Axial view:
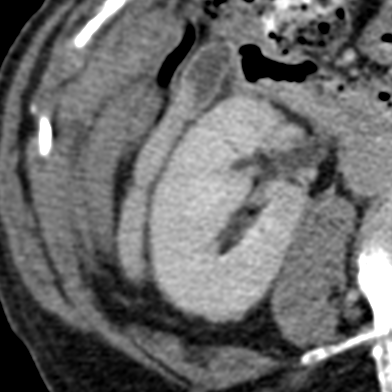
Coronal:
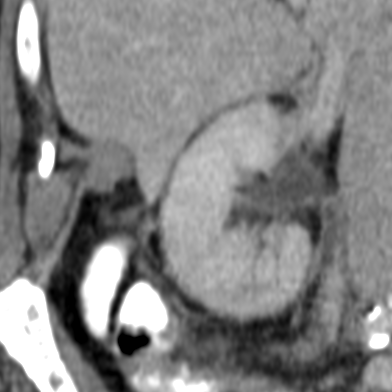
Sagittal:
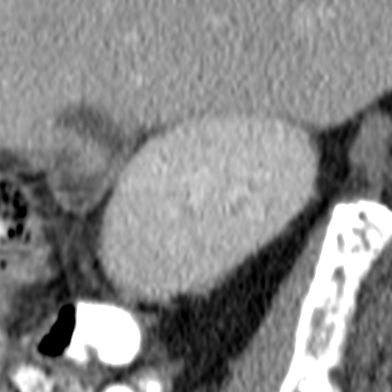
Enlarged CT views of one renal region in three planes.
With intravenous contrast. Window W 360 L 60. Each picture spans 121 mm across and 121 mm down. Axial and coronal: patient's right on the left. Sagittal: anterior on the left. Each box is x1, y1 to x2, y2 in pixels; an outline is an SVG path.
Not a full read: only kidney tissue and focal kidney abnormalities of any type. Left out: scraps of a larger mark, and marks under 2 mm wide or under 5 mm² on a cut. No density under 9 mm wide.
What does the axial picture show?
Right kidney tissue: x1=144 y1=94 x2=308 y2=324.
No focal abnormality is marked in the right kidney on this image.
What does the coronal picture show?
Right kidney tissue: x1=152 y1=100 x2=316 y2=322.
No focal abnormality is recorded in the right kidney on this cut.
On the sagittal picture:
Right kidney x1=94 y1=106 x2=321 y2=304.
No focal abnormality is recorded in the right kidney on this cut.